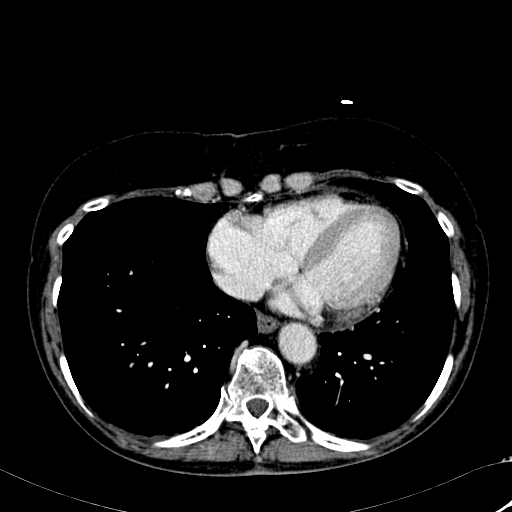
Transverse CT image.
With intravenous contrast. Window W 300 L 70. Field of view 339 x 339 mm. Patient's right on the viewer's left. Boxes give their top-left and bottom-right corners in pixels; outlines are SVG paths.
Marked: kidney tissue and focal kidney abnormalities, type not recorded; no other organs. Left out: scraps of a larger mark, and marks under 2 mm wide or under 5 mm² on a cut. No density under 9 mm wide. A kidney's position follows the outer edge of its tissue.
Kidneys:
No kidney is on this slice, which lies roughly 7 cm above the level of the kidney.